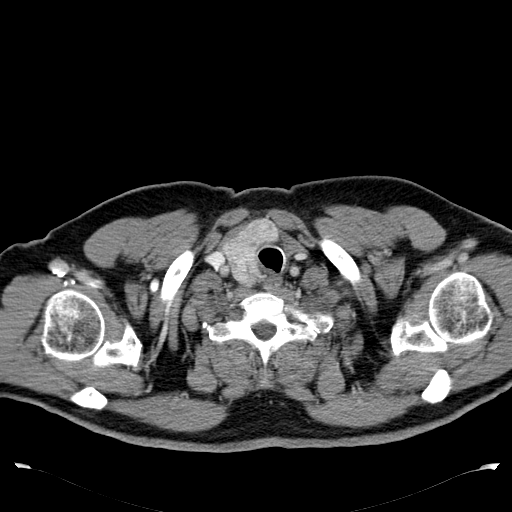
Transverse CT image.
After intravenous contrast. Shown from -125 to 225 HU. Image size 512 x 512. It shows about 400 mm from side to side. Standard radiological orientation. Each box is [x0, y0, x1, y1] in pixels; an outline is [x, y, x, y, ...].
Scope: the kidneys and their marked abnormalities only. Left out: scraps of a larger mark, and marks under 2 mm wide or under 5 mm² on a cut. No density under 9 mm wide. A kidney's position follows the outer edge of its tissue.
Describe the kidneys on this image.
The slice lies above the level of the kidneys, by about 28 cm; no kidney tissue is cut.